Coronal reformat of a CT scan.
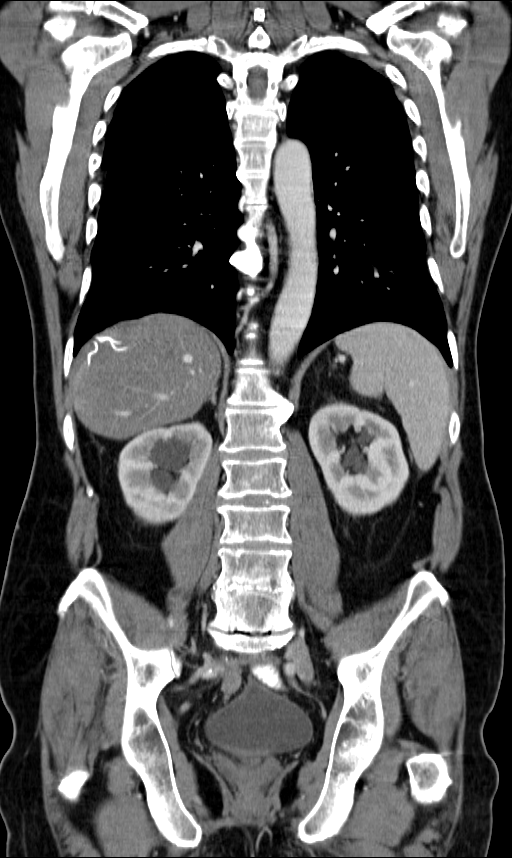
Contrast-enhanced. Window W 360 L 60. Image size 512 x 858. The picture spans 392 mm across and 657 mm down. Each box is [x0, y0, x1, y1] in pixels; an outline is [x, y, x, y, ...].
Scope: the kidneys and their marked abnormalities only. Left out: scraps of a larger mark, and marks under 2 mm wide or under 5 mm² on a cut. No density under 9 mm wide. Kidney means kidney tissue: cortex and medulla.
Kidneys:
Right kidney tissue: [117, 420, 214, 525]. Left kidney tissue: [307, 400, 411, 517].
No focal abnormality is marked in either kidney on this image.